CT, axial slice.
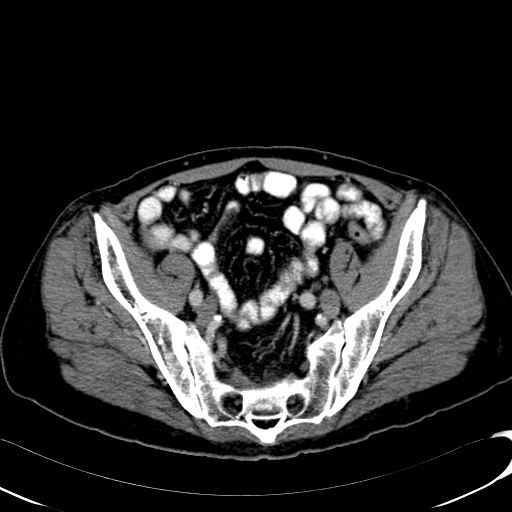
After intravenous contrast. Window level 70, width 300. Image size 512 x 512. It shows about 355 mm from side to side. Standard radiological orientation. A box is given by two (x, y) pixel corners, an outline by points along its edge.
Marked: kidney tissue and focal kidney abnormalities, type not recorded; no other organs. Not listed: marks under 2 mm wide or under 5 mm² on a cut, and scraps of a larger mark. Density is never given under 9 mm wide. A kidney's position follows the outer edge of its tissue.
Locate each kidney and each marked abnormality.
This slice is roughly 9 cm below the level of the kidneys and shows no kidney.